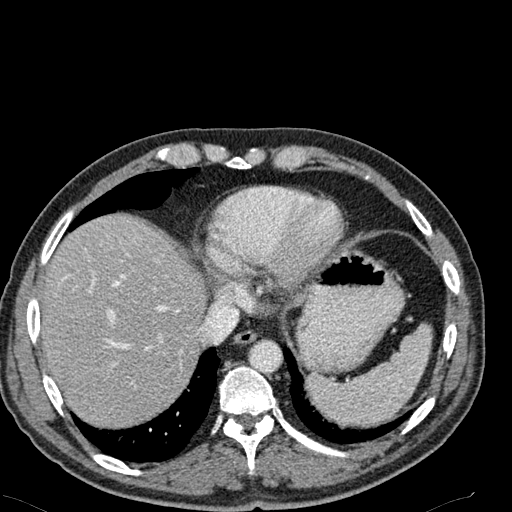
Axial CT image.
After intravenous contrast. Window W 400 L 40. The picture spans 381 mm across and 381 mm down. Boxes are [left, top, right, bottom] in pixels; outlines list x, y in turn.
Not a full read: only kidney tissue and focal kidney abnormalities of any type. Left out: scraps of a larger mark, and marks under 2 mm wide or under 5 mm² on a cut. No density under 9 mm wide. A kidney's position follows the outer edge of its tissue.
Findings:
No kidney is on this slice, which lies about 6 cm above the level of the kidneys.